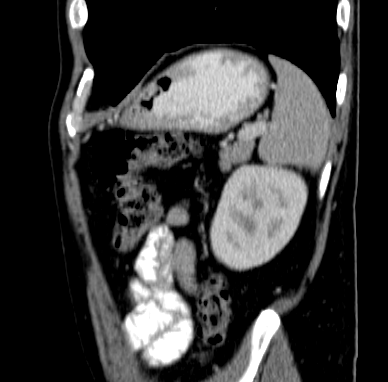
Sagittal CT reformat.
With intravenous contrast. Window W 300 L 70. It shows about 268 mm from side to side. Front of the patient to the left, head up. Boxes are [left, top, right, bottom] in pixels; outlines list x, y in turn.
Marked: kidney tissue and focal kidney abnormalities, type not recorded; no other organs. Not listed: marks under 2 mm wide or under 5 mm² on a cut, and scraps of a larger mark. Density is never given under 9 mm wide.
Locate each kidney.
Left kidney tissue: [208, 163, 309, 271].
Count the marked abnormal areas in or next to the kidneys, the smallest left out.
None.
The left kidney shows no marked focal abnormality here.